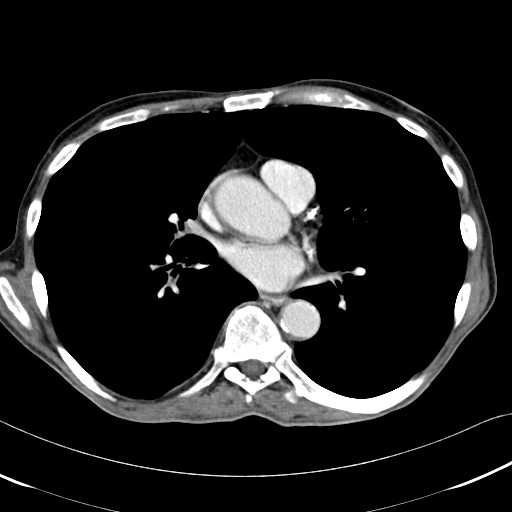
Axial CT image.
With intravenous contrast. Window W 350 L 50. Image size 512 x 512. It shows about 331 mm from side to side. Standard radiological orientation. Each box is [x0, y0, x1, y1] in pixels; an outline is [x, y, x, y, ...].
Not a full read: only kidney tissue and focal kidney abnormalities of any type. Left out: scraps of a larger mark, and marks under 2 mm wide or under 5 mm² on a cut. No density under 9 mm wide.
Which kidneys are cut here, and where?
This slice is about 9 cm above the level of the kidneys and shows no kidney.
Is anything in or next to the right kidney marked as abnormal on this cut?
No.
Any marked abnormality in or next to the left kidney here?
No.